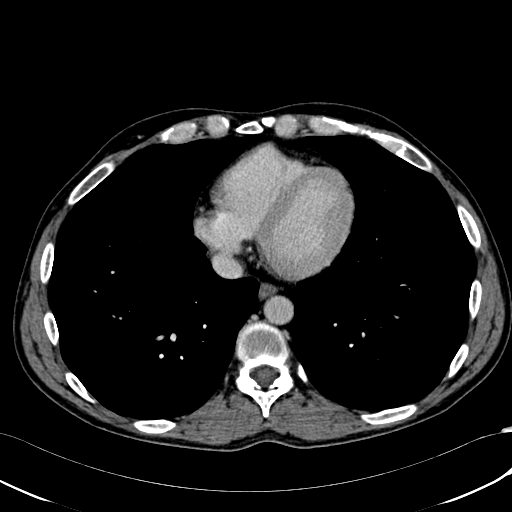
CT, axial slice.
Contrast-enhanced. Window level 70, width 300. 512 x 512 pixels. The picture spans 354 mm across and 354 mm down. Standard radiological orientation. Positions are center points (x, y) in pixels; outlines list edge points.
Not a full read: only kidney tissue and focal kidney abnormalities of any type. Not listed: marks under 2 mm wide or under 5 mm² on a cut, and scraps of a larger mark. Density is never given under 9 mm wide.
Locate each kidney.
The slice lies above the level of the kidneys, by roughly 9 cm; no kidney tissue is cut.
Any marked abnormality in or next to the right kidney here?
No.
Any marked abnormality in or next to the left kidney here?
No.